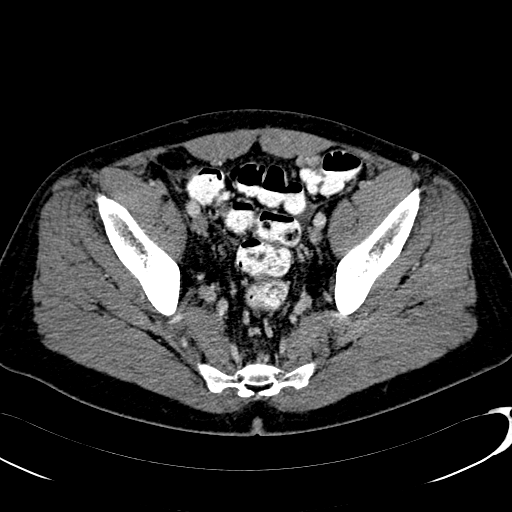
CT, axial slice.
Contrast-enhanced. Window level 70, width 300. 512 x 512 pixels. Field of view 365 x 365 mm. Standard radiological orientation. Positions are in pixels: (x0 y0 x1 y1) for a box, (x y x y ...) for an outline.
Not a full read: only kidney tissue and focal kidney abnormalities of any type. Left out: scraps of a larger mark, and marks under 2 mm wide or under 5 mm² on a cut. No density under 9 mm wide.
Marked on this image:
No kidney is on this slice, which lies roughly 14 cm below the level of the kidneys.